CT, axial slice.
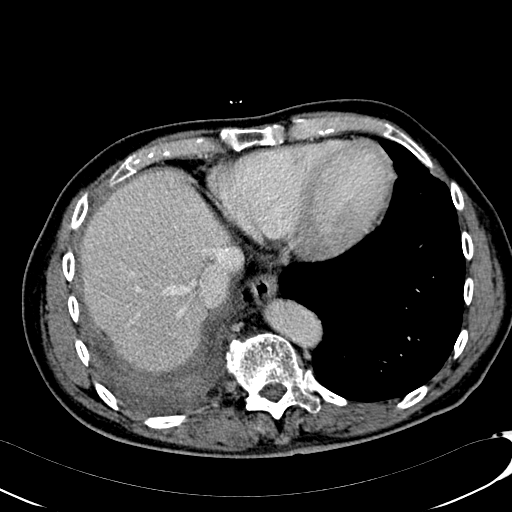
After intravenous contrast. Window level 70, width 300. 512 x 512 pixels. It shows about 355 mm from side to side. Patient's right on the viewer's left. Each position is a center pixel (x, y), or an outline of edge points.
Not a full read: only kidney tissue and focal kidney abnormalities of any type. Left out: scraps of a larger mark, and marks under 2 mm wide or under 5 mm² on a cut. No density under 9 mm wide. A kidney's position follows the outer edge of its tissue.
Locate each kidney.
No kidney is on this slice, which lies roughly 5 cm above the level of the kidneys.
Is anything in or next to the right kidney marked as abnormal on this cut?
No.
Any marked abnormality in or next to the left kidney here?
No.